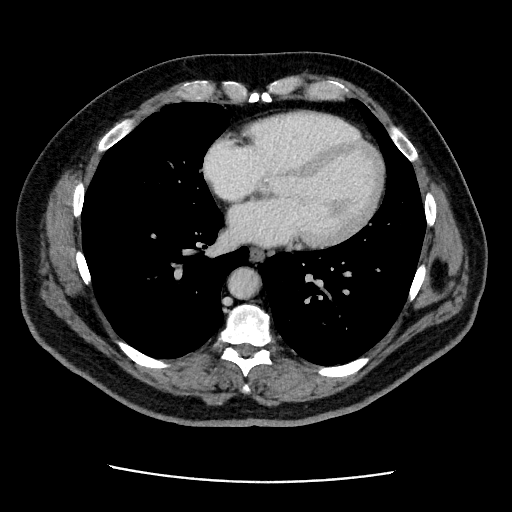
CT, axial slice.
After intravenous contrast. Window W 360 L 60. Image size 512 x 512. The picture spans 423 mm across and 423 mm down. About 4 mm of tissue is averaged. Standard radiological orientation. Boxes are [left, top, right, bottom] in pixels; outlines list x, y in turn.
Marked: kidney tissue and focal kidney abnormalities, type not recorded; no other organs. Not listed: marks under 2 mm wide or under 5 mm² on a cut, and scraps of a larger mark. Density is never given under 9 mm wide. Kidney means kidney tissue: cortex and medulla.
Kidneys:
This slice is about 10 cm above the level of the kidneys and shows no kidney.